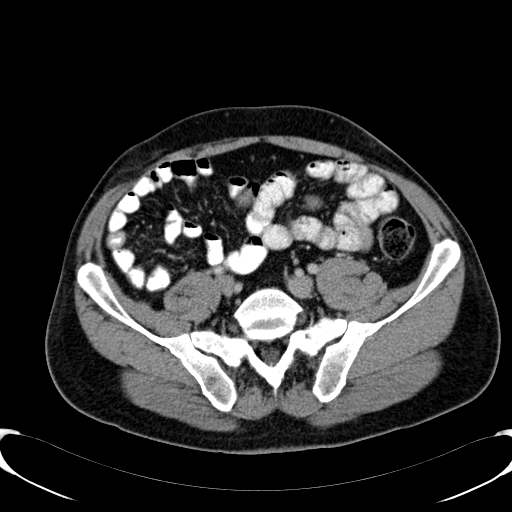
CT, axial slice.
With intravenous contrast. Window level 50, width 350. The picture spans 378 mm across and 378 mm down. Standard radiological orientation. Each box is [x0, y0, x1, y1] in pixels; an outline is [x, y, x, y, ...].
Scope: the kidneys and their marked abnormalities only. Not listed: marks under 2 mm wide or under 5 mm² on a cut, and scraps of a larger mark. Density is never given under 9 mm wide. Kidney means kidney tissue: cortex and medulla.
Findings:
No kidney is on this slice, which lies about 5 cm below the level of the kidney.